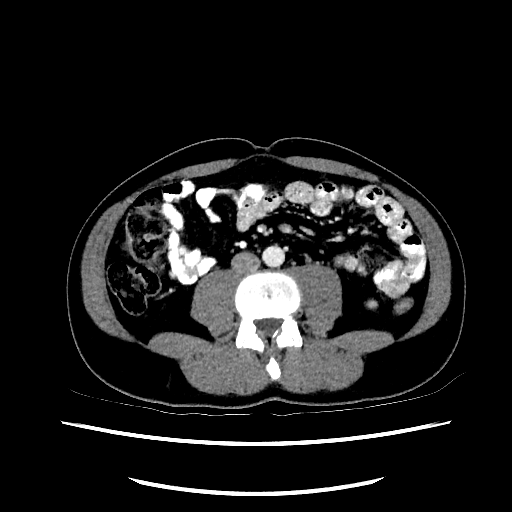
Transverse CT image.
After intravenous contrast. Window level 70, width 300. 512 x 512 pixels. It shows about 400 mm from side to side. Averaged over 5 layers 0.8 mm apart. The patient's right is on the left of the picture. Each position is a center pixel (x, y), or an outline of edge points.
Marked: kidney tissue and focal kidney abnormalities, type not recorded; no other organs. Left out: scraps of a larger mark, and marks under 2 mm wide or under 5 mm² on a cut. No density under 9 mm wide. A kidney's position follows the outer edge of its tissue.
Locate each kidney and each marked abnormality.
No kidney is on this slice, which lies less than 3 cm below the level of the kidneys.